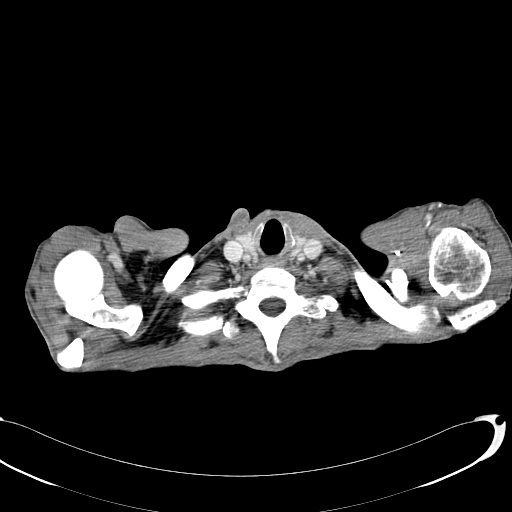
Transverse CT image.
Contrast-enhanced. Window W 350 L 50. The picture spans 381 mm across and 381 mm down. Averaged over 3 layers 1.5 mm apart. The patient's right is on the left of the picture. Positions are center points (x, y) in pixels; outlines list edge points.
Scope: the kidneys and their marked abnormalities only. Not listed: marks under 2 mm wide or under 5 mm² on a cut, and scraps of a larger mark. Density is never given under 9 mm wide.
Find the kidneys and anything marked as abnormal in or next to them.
No kidney is on this slice, which lies about 33 cm above the level of the kidney.